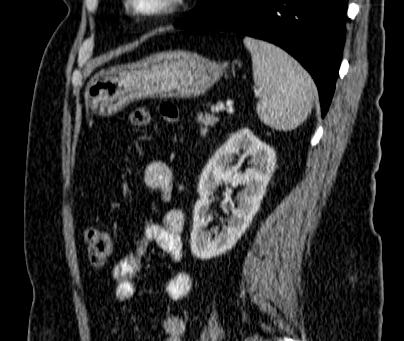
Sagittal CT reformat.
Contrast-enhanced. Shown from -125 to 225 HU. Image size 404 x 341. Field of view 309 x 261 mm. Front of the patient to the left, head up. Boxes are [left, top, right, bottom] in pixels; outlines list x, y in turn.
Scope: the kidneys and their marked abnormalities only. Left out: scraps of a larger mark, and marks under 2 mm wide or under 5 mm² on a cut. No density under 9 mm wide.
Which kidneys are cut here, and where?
Left kidney tissue: [189, 125, 278, 263].
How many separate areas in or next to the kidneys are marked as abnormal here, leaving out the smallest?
None.
No abnormality is recorded in the left kidney on this cut.